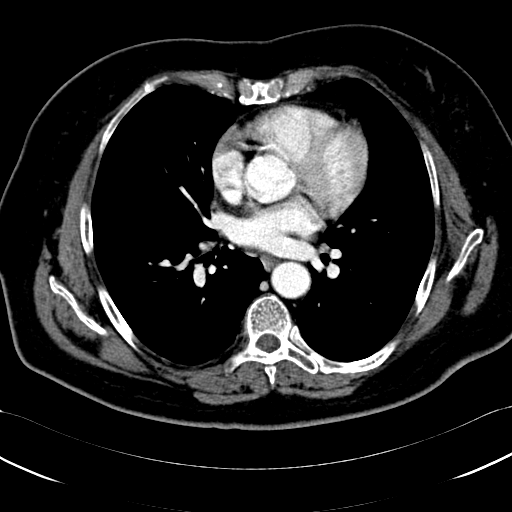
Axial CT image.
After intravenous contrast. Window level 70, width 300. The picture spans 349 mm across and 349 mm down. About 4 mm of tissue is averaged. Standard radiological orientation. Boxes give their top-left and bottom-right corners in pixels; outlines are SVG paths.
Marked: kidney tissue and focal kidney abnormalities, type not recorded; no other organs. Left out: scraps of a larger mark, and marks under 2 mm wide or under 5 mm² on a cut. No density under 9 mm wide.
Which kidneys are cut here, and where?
This slice is roughly 9 cm above the level of the kidneys and shows no kidney.
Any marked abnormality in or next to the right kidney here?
No.
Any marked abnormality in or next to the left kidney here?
No.